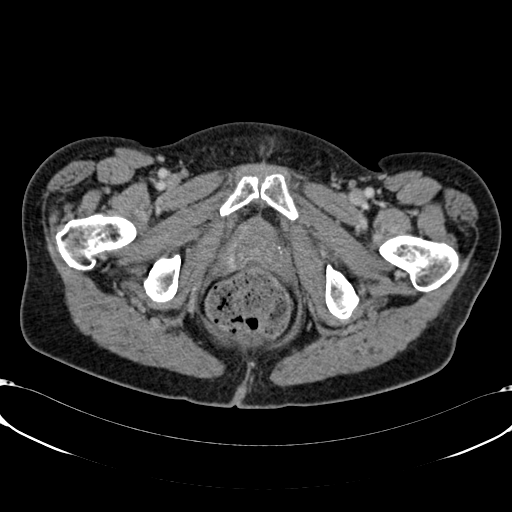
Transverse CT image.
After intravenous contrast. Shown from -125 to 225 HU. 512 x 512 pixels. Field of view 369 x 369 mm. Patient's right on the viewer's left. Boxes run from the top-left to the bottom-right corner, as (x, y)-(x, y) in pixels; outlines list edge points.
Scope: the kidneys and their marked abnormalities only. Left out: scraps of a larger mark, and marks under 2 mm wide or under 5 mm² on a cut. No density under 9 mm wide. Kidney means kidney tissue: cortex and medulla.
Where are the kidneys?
This slice is about 19 cm below the level of the kidneys and shows no kidney.
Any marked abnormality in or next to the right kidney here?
No.
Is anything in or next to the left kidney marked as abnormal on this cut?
No.